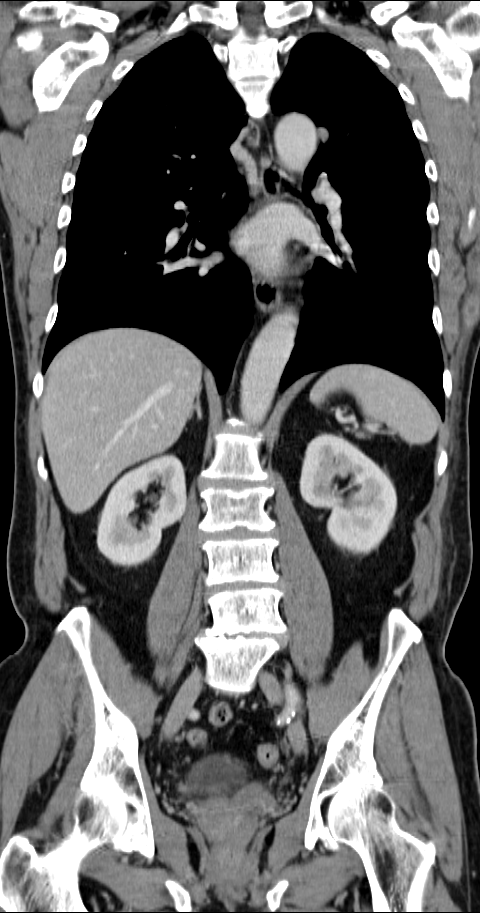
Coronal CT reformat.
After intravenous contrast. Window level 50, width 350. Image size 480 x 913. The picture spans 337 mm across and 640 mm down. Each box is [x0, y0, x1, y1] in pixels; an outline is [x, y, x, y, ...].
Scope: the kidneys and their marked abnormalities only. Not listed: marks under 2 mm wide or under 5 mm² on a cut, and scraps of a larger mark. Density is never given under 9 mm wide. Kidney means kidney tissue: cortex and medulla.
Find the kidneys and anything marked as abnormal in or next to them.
Right kidney tissue: outline [163, 456, 175, 456, 178, 458, 183, 466, 183, 472, 185, 475, 186, 483, 185, 511, 178, 522, 162, 530, 158, 546, 148, 560, 134, 566, 124, 566, 116, 564, 106, 557, 98, 547, 99, 522, 108, 496, 112, 488, 123, 475, 141, 466, 146, 462]. Left kidney tissue: outline [319, 434, 335, 434, 345, 439, 349, 443, 352, 443, 366, 456, 372, 459, 388, 475, 393, 484, 396, 492, 397, 505, 392, 524, 382, 542, 369, 553, 355, 553, 337, 545, 329, 535, 327, 528, 331, 512, 328, 509, 319, 509, 313, 507, 307, 503, 302, 496, 300, 490, 300, 479, 307, 447, 309, 443].
No focal abnormality is marked in either kidney on this image.